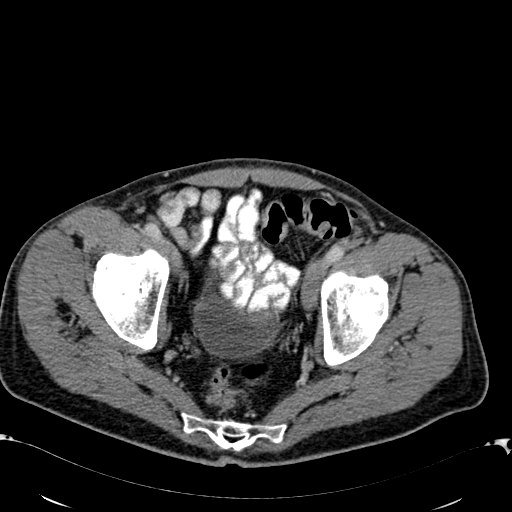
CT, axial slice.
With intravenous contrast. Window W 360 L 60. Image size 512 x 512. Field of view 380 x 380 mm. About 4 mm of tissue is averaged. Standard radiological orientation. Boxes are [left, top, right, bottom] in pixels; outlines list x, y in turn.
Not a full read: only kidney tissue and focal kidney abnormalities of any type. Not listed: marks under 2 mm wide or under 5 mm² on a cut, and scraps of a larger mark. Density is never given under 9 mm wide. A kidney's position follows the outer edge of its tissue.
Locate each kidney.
No kidney is on this slice, which lies roughly 7 cm below the level of the kidneys.
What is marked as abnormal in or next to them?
None.